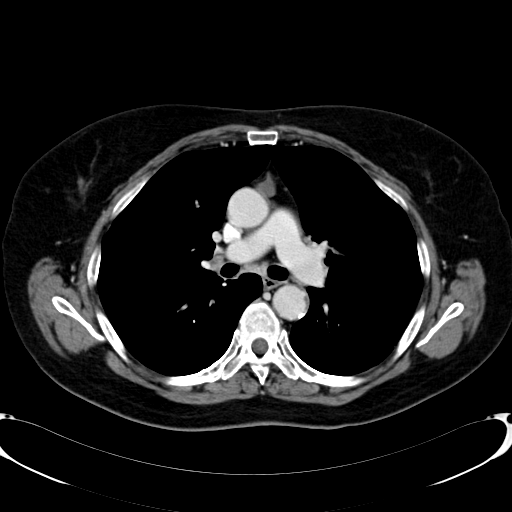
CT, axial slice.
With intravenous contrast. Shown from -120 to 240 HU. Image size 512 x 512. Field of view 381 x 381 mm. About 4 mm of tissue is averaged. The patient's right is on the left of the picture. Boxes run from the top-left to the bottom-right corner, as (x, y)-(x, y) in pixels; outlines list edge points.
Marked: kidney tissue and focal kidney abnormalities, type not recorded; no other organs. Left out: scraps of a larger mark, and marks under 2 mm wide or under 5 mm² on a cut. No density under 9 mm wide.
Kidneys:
The slice lies above the level of the kidney, by roughly 15 cm; no kidney tissue is cut.